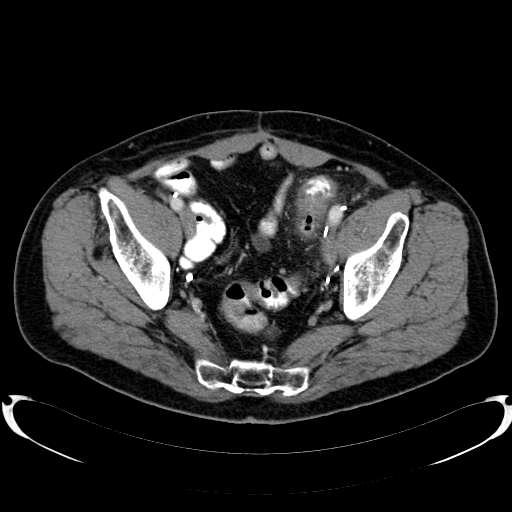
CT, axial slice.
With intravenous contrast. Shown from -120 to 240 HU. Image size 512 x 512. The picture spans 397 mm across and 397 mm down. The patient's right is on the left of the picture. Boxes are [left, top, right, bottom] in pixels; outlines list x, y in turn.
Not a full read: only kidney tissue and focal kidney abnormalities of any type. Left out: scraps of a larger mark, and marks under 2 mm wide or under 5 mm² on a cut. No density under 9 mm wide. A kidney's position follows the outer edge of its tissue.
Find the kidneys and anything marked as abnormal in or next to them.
This slice is roughly 12 cm below the level of the kidneys and shows no kidney.